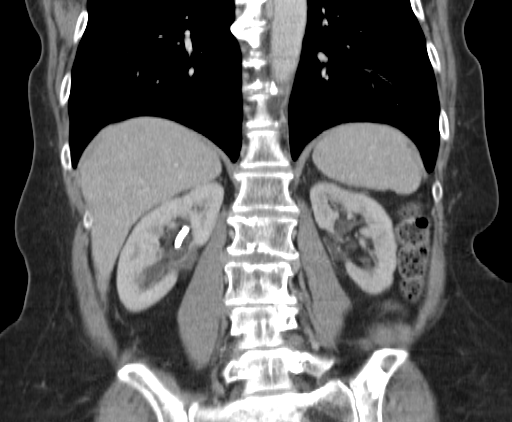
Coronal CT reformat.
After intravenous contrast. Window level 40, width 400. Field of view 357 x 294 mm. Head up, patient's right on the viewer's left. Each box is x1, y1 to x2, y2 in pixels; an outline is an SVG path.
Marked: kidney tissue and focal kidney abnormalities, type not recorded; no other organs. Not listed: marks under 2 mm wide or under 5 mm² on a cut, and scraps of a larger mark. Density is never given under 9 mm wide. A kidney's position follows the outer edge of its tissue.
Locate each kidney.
Right kidney x1=115 y1=181 x2=225 y2=313. The left renal parenchyma is at x1=308 y1=180 x2=399 y2=297.
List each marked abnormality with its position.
No focal abnormality is marked in either kidney on this image.